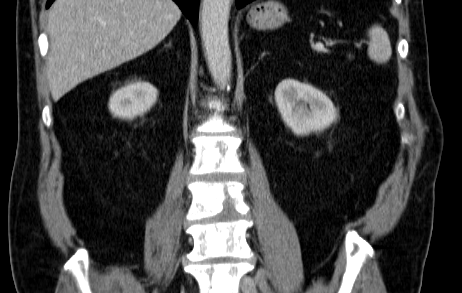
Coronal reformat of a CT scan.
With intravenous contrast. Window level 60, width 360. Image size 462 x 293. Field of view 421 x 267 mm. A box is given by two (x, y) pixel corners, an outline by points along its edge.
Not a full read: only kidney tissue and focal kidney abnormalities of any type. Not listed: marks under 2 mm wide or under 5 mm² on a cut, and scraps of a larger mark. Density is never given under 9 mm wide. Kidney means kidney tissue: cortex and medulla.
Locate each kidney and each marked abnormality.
Right kidney tissue: (106, 79)-(160, 123). Left kidney tissue: (273, 77)-(339, 137).
| Finding and side | Description | Size on this cut | Attenuation | Position |
|---|---|---|---|---|
| abnormality, right kidney | only its edge is cut here | - | - | (135, 113)-(144, 118) |